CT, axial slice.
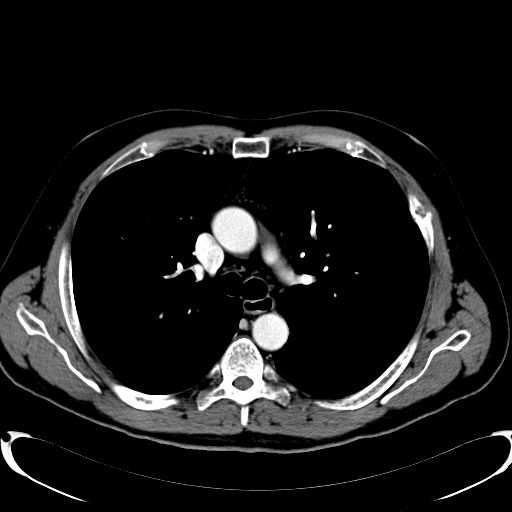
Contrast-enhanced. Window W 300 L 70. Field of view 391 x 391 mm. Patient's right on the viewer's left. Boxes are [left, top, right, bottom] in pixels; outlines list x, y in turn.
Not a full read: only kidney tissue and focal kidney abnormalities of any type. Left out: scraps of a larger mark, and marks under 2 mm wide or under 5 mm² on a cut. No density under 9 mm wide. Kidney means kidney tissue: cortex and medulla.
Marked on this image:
This slice is about 20 cm above the level of the kidney and shows no kidney.